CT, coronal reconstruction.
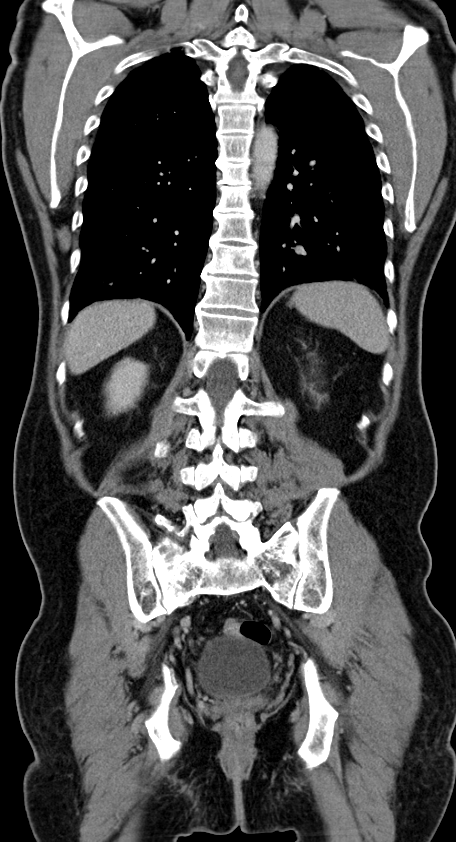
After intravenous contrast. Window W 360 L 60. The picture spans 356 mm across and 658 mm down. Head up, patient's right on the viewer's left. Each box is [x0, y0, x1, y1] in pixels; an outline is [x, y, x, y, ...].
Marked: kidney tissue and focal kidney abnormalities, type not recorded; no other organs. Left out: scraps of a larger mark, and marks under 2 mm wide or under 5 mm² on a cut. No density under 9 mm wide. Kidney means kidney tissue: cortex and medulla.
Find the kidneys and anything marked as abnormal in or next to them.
Right kidney tissue: [103, 359, 149, 411]. The left kidney is not seen on this cut.
The right kidney shows no marked abnormality here.